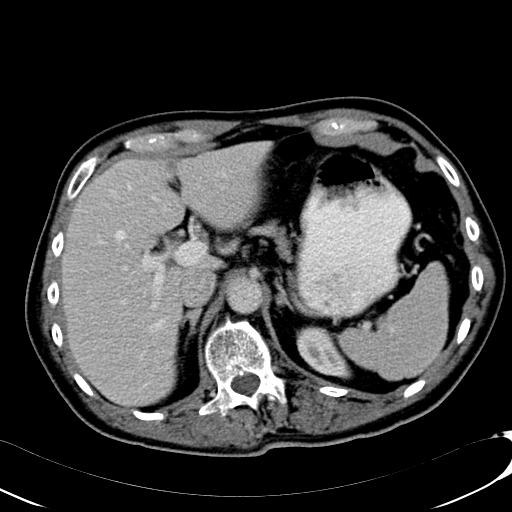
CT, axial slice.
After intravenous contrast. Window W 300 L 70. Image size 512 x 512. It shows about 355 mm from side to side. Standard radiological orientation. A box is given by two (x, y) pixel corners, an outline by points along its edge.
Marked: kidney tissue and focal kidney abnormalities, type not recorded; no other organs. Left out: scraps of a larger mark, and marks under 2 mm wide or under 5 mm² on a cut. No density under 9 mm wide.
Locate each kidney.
No right kidney on this image. The left renal parenchyma is at (296, 326)-(351, 378), cut through its upper third.
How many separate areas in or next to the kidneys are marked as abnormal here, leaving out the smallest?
None.
No focal abnormality is recorded in the left kidney on this cut.